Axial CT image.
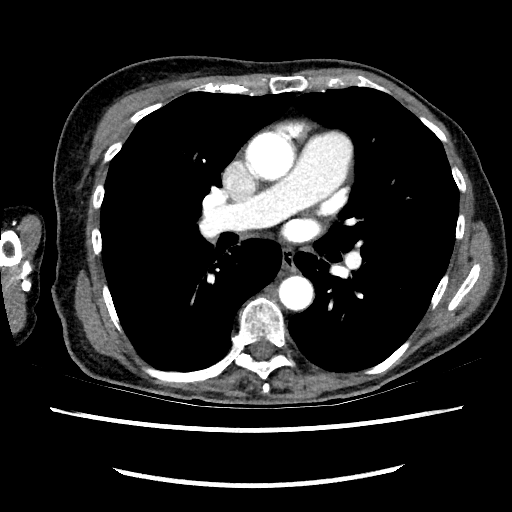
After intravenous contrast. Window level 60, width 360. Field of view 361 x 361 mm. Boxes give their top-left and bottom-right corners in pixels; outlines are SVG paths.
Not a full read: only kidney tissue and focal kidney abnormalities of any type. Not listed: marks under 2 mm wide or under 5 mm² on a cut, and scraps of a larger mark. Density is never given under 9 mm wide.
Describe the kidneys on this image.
The slice lies above the level of the kidneys, by roughly 10 cm; no kidney tissue is cut.